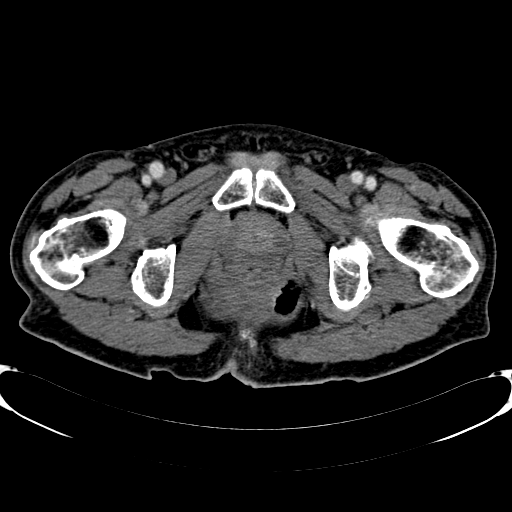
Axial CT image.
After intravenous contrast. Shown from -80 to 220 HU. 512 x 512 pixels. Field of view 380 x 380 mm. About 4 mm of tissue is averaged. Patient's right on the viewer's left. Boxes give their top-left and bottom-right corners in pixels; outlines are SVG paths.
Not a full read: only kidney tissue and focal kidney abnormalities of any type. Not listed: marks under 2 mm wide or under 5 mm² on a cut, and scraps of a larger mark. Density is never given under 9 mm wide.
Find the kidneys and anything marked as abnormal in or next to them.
The slice lies below the level of the kidneys, by about 22 cm; no kidney tissue is cut.